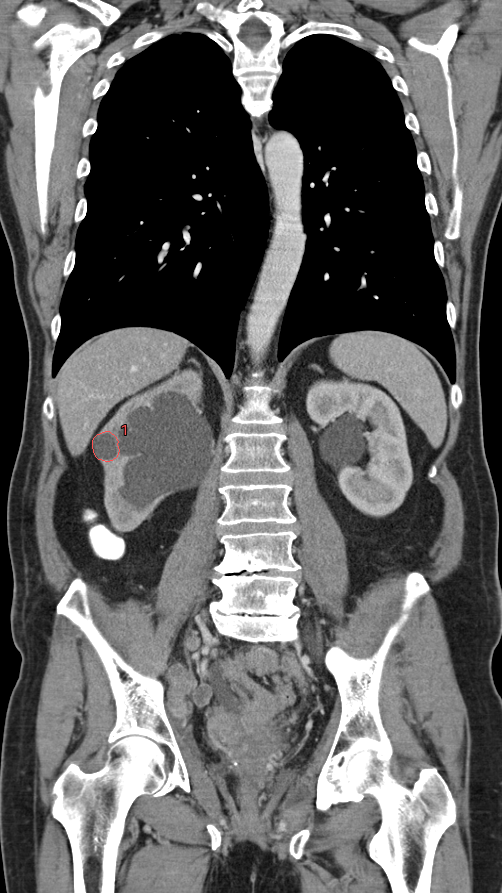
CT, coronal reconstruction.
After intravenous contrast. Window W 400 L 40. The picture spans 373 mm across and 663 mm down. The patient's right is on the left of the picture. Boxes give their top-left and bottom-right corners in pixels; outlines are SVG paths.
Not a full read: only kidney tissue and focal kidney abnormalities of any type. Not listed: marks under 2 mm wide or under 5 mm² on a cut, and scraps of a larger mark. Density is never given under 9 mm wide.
Right kidney tissue: outline M186 369L194 370L199 378L201 385V398L192 400L181 393L175 391L161 394L152 403L145 405L144 407L139 409L128 420L120 434L119 444L121 449L128 456L129 461L125 469L123 479L117 490V492L122 498L138 506H144L147 503L163 496V499L156 506L148 518L139 526L131 531H121L114 526L107 512L105 504L106 473L100 462L101 458L108 460L113 458L117 454V443L115 438L108 433L99 436L98 435L110 422L116 412L130 398L151 390L156 386L175 377Z. Left kidney x1=305 y1=379 x2=415 y2=518.
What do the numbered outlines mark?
1. 2.0 x 1.9 cm lesion of the right kidney, attenuation near 5 HU, close to water in density.